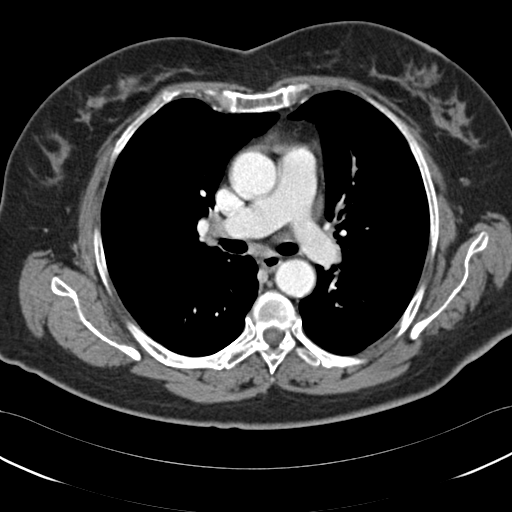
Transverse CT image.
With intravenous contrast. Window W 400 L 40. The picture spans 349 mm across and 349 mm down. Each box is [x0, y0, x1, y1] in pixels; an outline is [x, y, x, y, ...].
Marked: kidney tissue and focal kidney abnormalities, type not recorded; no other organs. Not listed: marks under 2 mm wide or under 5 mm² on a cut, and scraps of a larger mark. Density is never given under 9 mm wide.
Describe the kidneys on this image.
This slice is about 12 cm above the level of the kidneys and shows no kidney.